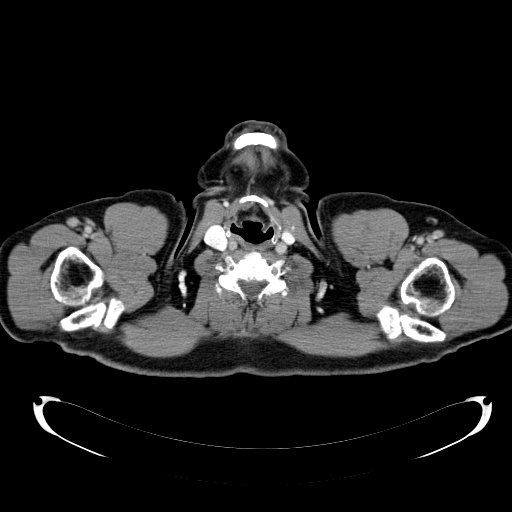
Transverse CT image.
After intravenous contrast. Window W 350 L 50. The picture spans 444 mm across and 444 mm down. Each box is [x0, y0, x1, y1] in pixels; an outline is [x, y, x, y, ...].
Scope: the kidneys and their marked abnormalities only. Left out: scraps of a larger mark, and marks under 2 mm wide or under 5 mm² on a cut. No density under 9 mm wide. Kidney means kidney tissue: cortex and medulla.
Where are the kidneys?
No kidney is on this slice, which lies roughly 32 cm above the level of the kidneys.
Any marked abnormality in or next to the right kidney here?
No.
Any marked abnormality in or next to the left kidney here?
No.